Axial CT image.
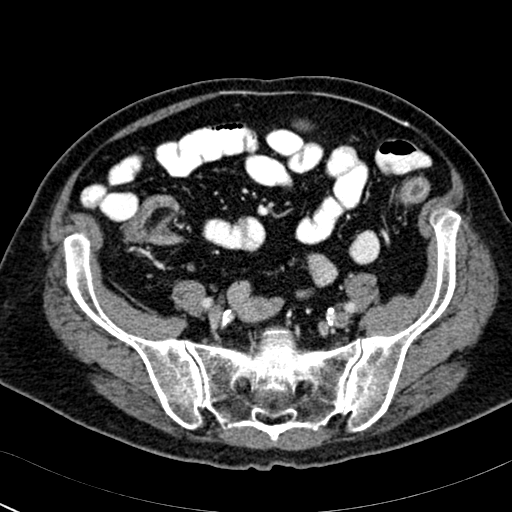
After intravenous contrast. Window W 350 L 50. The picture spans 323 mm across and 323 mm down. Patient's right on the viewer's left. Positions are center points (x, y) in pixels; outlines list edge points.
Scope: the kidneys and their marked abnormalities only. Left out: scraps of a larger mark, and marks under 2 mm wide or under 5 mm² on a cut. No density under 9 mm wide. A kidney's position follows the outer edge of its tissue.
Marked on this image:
No kidney is on this slice, which lies roughly 8 cm below the level of the kidneys.